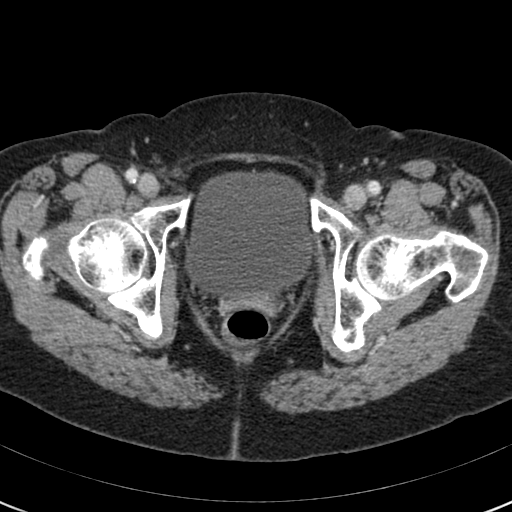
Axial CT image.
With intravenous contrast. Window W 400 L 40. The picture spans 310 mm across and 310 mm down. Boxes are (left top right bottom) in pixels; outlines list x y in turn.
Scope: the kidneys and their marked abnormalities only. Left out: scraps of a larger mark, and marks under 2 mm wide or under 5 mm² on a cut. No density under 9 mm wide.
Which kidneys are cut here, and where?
No kidney is on this slice, which lies roughly 21 cm below the level of the kidneys.
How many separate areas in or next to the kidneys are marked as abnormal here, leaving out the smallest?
None.